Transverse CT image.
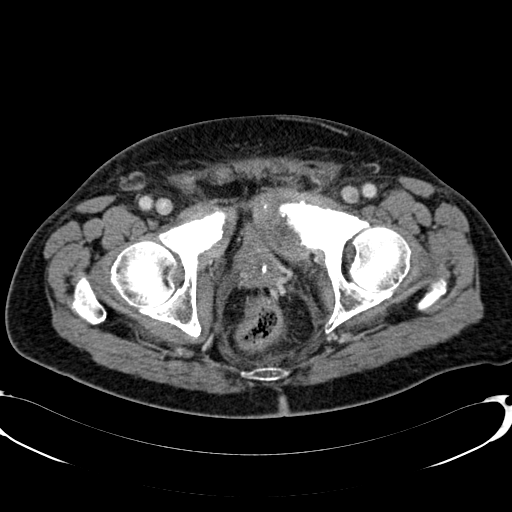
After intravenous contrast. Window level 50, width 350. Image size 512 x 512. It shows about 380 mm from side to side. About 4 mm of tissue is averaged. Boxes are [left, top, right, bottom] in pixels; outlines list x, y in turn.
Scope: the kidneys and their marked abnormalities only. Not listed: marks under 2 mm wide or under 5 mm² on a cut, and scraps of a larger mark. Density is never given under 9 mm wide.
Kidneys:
No kidney is on this slice, which lies about 18 cm below the level of the kidneys.